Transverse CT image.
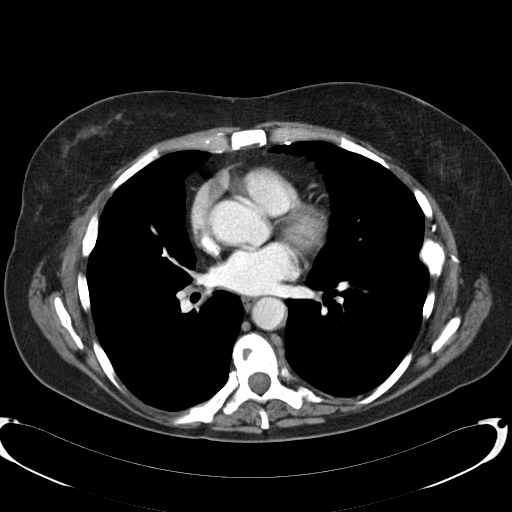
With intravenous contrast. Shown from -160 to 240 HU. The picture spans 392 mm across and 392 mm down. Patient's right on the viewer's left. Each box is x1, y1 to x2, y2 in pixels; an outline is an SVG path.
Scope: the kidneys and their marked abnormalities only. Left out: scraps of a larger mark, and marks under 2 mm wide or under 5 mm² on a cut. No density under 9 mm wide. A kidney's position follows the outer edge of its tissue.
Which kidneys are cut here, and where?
The slice lies above the level of the kidneys, by about 14 cm; no kidney tissue is cut.
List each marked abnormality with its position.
None.